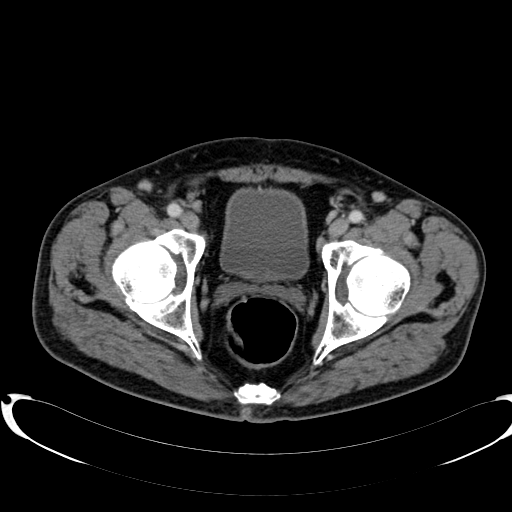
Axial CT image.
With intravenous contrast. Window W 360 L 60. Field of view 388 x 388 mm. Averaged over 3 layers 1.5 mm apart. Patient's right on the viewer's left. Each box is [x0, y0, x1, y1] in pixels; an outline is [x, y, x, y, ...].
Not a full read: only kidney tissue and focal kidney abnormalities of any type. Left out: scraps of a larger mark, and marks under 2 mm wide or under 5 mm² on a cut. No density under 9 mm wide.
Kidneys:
This slice is about 14 cm below the level of the kidneys and shows no kidney.